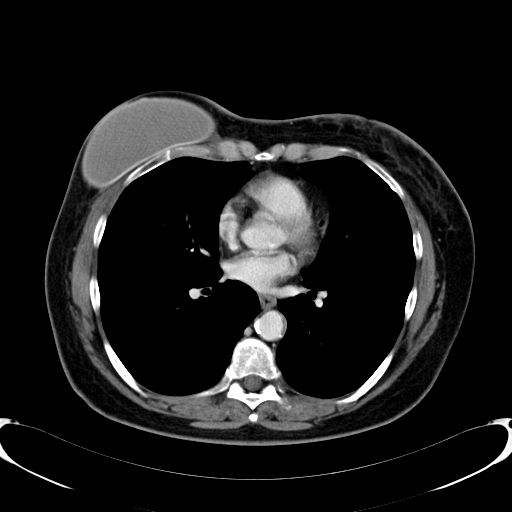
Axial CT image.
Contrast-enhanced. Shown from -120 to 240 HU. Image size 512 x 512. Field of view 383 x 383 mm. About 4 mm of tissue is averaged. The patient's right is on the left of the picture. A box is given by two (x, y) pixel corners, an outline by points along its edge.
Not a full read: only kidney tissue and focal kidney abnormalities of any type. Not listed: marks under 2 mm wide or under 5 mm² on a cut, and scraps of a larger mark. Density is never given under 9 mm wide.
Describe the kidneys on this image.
No kidney is on this slice, which lies about 12 cm above the level of the kidneys.